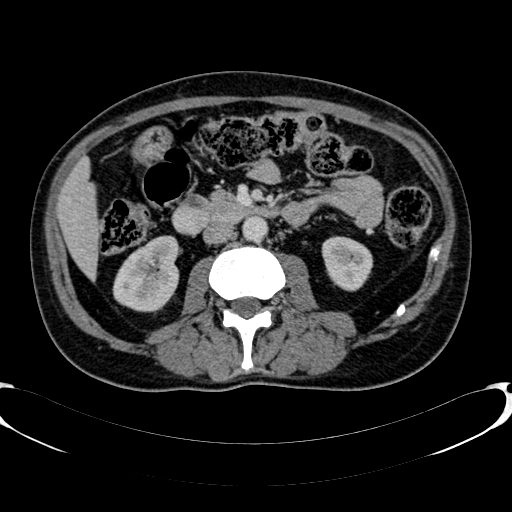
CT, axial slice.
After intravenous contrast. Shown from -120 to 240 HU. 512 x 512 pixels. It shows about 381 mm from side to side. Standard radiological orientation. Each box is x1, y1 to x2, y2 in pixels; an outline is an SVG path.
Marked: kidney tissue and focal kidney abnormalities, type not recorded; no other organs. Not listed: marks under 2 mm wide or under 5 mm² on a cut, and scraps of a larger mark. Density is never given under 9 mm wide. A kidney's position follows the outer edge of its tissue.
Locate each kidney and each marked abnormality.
Right kidney tissue: outline M162 236H171L175 238L179 245V254L177 255L175 260L176 268H178L179 271V281L178 285L176 286L175 292L173 293L167 304L163 308L157 310L156 312H140L139 310L128 308L127 306L120 304L114 297L113 290L114 281L116 280L118 270L121 268V266L124 264V262L129 257L130 254L140 249L141 247L147 245L153 239Z. Left kidney tissue: outline M335 236L349 238L353 241L359 242L361 245L367 247L372 255V270L370 277L364 283V285L355 292H348L347 290H344L337 286L329 277L327 268L325 267L323 258V243L327 239Z; the slice crosses its lower pole.
No abnormality is recorded in either kidney on this cut.